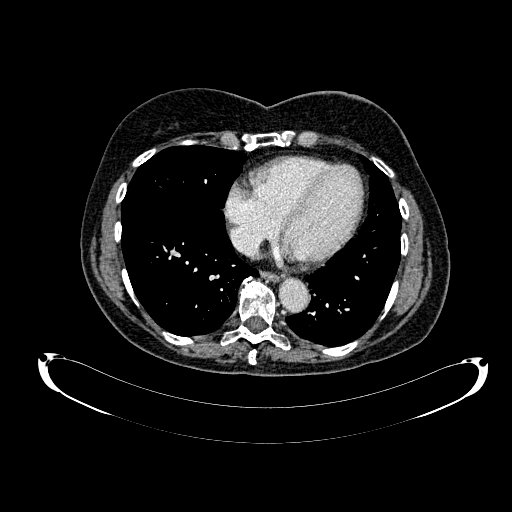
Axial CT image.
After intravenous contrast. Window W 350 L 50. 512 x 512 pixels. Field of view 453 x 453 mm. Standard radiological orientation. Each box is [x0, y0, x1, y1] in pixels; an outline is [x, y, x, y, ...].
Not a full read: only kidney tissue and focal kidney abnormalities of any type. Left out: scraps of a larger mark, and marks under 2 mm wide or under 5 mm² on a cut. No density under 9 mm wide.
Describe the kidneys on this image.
No kidney is on this slice, which lies roughly 9 cm above the level of the kidneys.